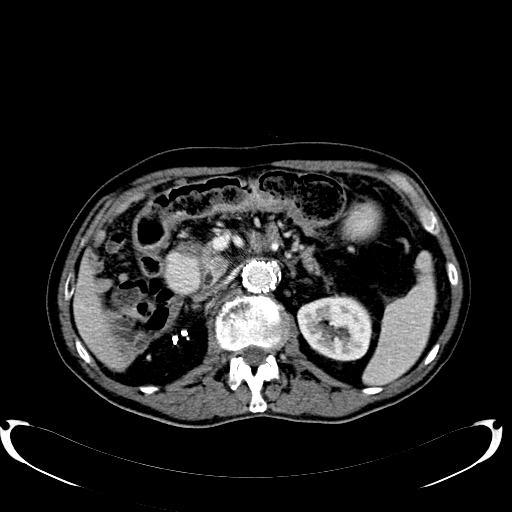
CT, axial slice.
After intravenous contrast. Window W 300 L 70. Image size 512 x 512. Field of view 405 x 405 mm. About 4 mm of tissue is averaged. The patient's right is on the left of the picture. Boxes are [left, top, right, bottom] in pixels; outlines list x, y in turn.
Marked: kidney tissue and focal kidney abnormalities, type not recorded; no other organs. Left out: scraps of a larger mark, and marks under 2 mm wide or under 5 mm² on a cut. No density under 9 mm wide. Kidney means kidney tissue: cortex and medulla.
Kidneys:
The right kidney is absent. Left kidney [296, 295, 374, 362], at the level of its upper third.
No focal abnormality is marked in the left kidney on this image.